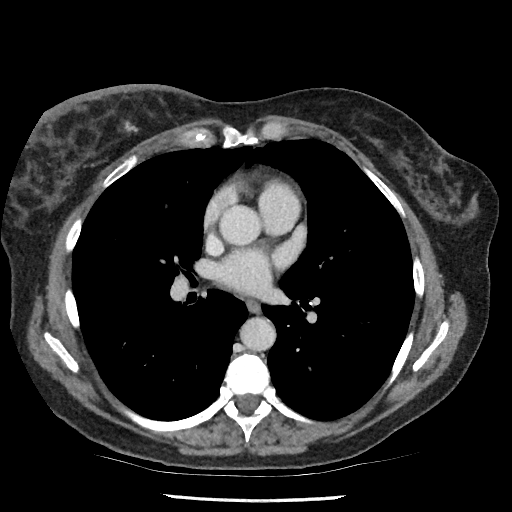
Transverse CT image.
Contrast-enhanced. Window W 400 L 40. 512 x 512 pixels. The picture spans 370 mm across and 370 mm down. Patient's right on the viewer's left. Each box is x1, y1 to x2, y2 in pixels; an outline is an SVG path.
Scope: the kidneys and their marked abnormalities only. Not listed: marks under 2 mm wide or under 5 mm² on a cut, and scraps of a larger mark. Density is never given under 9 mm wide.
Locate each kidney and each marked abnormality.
This slice is roughly 13 cm above the level of the kidneys and shows no kidney.